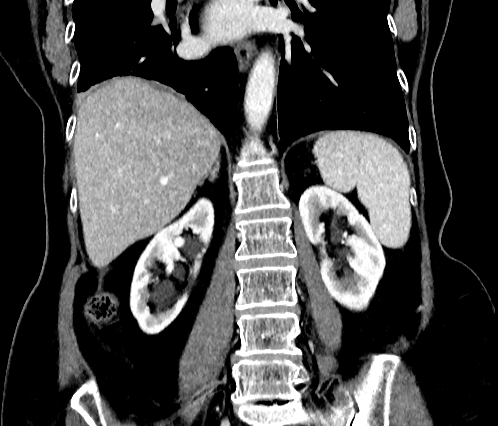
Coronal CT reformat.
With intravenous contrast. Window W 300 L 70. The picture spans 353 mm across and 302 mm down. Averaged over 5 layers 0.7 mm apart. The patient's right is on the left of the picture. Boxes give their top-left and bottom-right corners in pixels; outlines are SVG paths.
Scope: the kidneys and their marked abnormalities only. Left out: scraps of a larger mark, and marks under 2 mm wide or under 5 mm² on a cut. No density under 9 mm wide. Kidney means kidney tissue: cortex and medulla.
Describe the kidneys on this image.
Right kidney x1=127 y1=196 x2=216 y2=336. Left kidney x1=297 y1=183 x2=388 y2=311.
No focal abnormality is marked in either kidney on this image.